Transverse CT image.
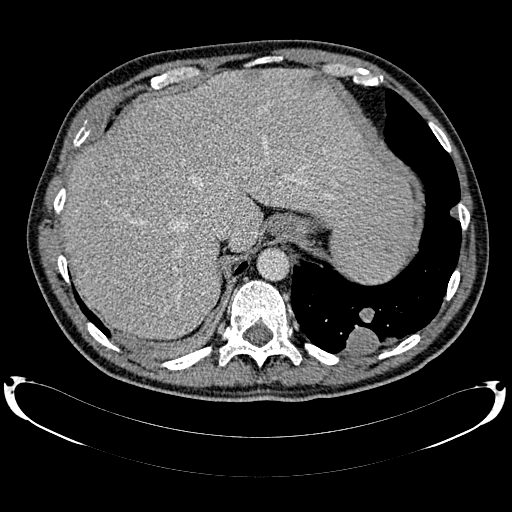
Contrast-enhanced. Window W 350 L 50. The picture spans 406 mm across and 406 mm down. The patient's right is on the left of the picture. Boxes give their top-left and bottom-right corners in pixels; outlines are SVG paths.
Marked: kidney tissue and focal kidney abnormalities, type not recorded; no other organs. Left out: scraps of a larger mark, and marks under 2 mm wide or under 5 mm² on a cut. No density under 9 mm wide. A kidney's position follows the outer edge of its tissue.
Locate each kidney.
No kidney is on this slice, which lies about 3 cm above the level of the kidneys.
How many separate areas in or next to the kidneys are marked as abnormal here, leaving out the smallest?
None.